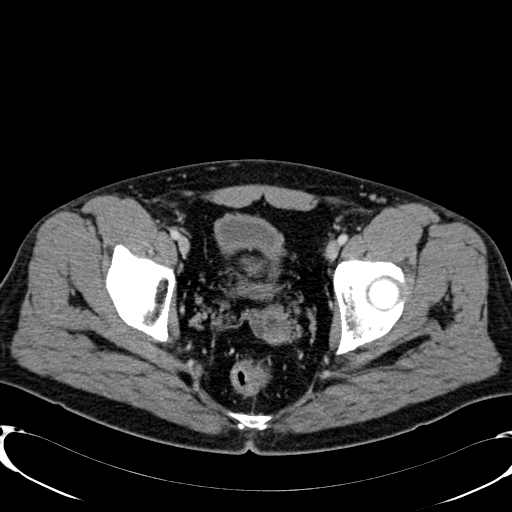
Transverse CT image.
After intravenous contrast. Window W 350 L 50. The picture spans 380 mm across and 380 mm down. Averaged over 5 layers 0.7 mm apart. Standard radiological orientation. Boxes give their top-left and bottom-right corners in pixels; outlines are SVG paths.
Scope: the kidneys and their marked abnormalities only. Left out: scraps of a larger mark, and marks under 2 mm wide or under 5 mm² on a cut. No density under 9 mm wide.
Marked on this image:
No kidney is on this slice, which lies roughly 20 cm below the level of the kidneys.